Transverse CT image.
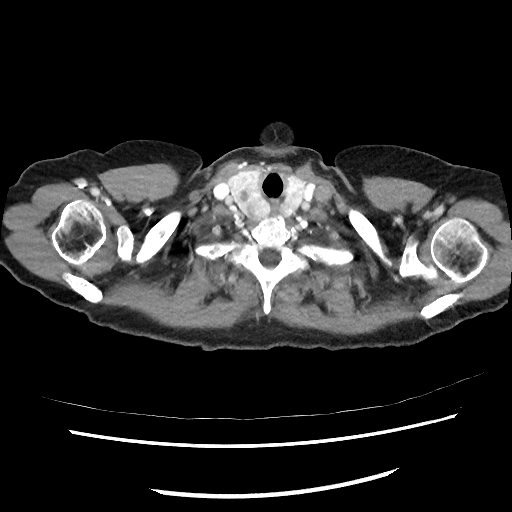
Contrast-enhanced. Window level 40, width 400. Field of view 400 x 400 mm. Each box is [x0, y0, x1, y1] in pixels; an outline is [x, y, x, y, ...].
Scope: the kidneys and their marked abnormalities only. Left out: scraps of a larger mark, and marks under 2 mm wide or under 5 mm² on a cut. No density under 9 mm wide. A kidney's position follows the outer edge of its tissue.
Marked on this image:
The slice lies above the level of the kidneys, by about 24 cm; no kidney tissue is cut.